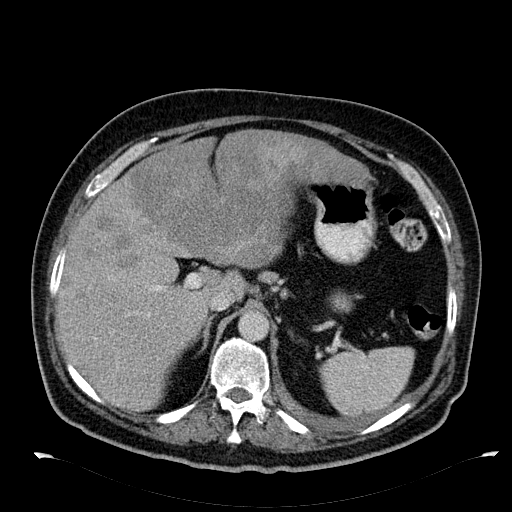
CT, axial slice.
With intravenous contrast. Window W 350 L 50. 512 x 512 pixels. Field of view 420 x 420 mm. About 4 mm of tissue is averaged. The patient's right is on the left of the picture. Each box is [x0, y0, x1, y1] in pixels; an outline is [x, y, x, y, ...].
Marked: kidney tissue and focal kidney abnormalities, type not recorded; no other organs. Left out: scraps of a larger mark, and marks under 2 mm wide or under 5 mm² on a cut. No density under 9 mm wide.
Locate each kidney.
No kidney is on this slice, which lies less than 3 cm above the level of the kidneys.
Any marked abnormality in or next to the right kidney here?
No.
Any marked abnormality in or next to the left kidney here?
No.